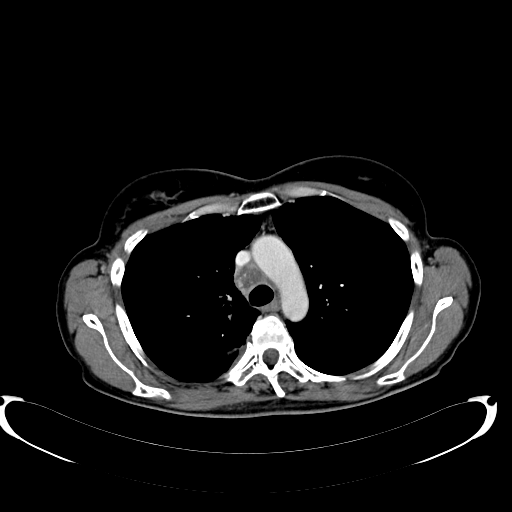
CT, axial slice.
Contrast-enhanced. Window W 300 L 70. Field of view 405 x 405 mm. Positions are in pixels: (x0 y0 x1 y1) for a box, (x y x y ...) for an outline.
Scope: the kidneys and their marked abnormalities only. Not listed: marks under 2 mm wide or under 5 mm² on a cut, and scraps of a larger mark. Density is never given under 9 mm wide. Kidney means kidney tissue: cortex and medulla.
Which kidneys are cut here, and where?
The slice lies above the level of the kidney, by about 19 cm; no kidney tissue is cut.
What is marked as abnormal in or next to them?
None.